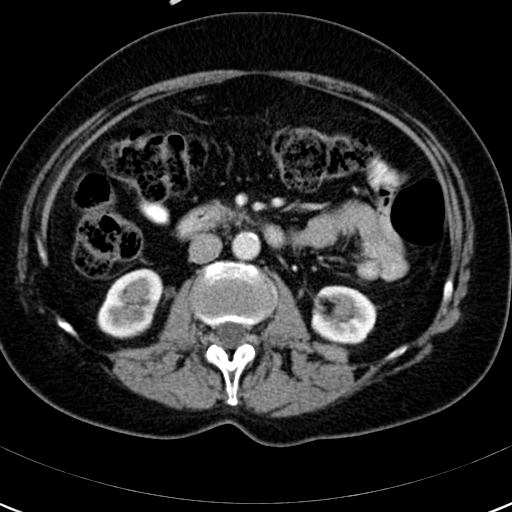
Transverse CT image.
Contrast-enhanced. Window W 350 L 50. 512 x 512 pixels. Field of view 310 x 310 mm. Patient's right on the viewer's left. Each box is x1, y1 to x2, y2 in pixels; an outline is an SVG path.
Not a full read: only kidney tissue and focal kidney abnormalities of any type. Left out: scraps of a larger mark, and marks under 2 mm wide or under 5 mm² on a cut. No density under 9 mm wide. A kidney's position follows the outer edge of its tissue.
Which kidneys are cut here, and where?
Right kidney tissue: x1=96 y1=267 x2=164 y2=339, at the level of its lower pole. Left kidney tissue: x1=310 y1=283 x2=377 y2=344, cut through its lower pole.
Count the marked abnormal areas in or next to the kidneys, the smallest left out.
None.
No focal lesion is recorded in either kidney on this cut.